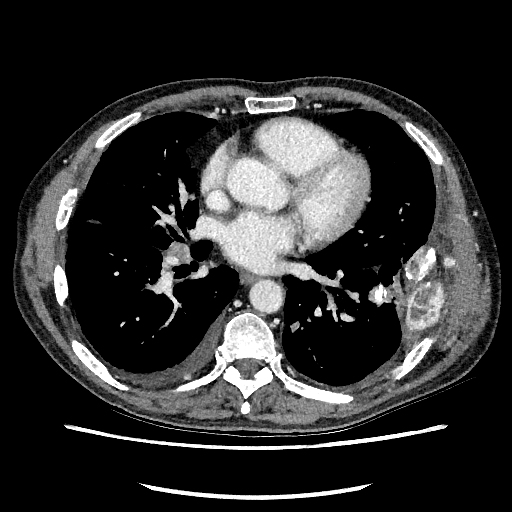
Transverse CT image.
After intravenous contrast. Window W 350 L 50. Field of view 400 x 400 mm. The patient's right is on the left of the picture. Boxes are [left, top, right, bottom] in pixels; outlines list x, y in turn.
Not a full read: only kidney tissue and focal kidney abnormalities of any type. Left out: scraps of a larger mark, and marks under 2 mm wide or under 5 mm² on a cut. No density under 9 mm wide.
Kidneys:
No kidney is on this slice, which lies roughly 9 cm above the level of the kidneys.